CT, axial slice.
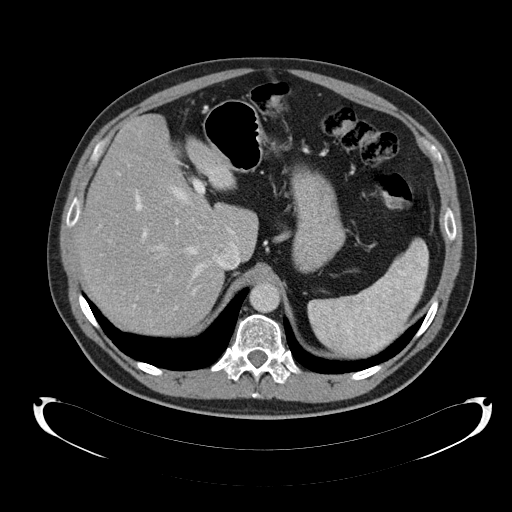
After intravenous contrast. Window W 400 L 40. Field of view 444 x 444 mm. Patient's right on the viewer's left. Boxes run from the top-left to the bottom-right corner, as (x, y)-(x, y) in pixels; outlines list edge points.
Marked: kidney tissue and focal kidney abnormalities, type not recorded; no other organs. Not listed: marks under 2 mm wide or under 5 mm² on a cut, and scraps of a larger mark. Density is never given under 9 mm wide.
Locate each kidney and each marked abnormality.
The slice lies above the level of the kidneys, by roughly 3 cm; no kidney tissue is cut.